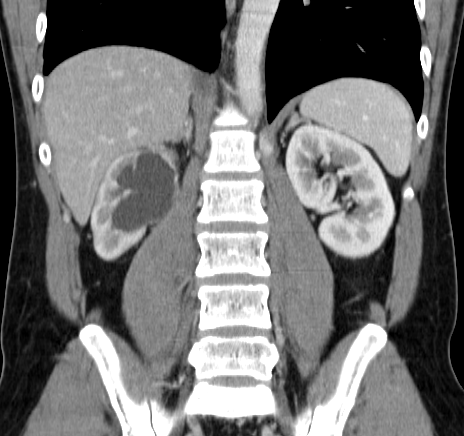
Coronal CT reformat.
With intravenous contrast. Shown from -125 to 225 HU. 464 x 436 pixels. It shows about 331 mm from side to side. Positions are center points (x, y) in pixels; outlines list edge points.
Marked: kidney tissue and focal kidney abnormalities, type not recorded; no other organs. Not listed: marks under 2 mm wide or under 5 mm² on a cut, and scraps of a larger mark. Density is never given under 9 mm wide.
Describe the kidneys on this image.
Right kidney tissue: in two parts, outline (132, 150) (139, 150) (140, 152) (138, 159) (120, 173) (117, 182) (118, 194) (116, 208) (114, 212) (114, 221) (121, 228) (130, 229) (139, 225) (146, 225) (146, 231) (141, 240) (127, 252) (118, 257) (116, 260) (107, 261) (104, 260) (96, 252) (94, 248) (91, 227) (91, 215) (96, 203) (99, 188) (104, 181) (113, 160) (126, 152) and center (166, 155). Left kidney tissue: outline (306, 123) (335, 131) (340, 134) (346, 135) (352, 139) (355, 139) (358, 143) (360, 143) (370, 152) (384, 174) (386, 184) (392, 196) (395, 208) (395, 216) (391, 227) (382, 244) (368, 256) (343, 256) (329, 248) (320, 237) (319, 226) (323, 219) (337, 212) (342, 214) (350, 214) (357, 208) (358, 206) (354, 200) (354, 191) (351, 185) (351, 179) (349, 177) (339, 175) (338, 170) (340, 168) (336, 164) (332, 164) (327, 159) (322, 157) (315, 164) (315, 169) (318, 176) (328, 186) (328, 193) (326, 197) (323, 199) (323, 202) (315, 209) (308, 208) (304, 205) (291, 182) (285, 164) (286, 154) (288, 151) (289, 144) (291, 142) (292, 135) (300, 126).
No focal abnormality is marked in either kidney on this image.